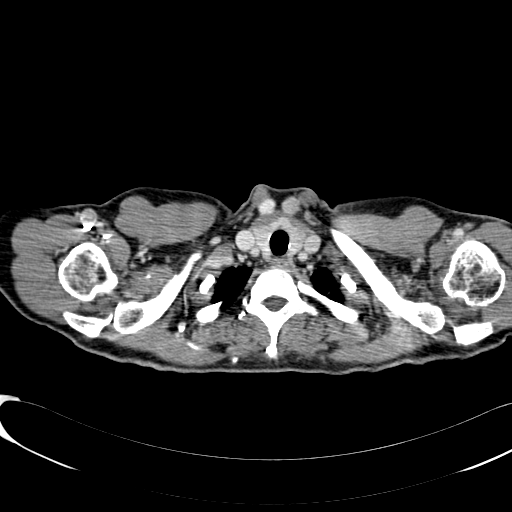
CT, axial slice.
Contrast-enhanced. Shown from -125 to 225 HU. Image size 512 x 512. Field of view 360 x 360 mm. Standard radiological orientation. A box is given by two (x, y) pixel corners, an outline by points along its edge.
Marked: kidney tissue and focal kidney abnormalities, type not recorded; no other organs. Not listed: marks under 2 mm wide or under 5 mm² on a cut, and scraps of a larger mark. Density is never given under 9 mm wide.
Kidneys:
The slice lies above the level of the kidneys, by about 25 cm; no kidney tissue is cut.